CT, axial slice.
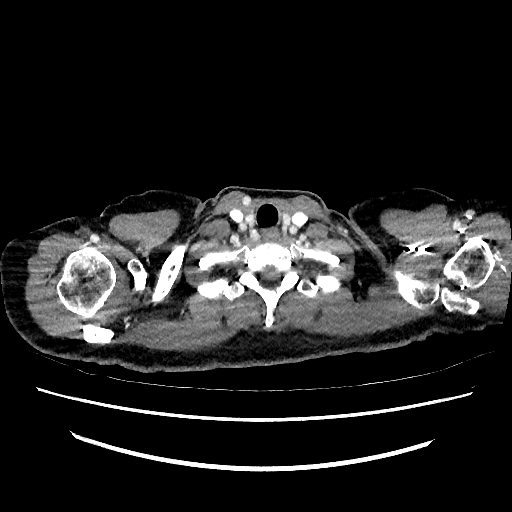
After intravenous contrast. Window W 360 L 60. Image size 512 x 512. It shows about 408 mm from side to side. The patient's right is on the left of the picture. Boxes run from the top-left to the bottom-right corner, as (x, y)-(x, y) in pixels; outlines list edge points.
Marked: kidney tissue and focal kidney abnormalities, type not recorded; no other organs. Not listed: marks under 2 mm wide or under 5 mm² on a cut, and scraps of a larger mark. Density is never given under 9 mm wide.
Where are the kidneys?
This slice is roughly 27 cm above the level of the kidneys and shows no kidney.
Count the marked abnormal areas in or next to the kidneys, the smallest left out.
None.